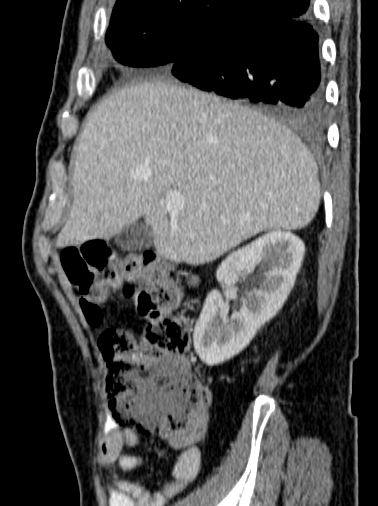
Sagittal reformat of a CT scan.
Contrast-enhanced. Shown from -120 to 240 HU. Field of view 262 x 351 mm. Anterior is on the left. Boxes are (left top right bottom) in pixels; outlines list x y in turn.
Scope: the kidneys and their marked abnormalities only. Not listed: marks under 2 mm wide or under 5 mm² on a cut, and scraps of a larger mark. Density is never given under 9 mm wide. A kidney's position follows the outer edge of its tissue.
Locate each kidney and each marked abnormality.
Right kidney tissue: (192 229 307 368).
No focal abnormality is marked in the right kidney on this image.